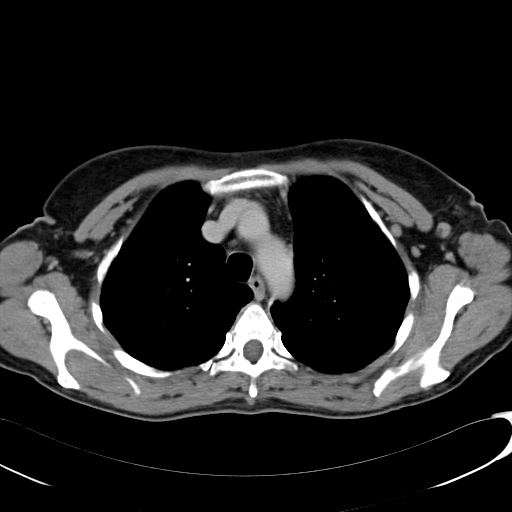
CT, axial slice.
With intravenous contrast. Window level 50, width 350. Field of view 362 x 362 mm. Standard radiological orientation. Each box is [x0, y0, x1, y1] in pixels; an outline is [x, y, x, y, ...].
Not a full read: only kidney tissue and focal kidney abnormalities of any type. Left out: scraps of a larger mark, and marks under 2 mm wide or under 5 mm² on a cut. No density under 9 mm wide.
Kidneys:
The slice lies above the level of the kidneys, by about 17 cm; no kidney tissue is cut.